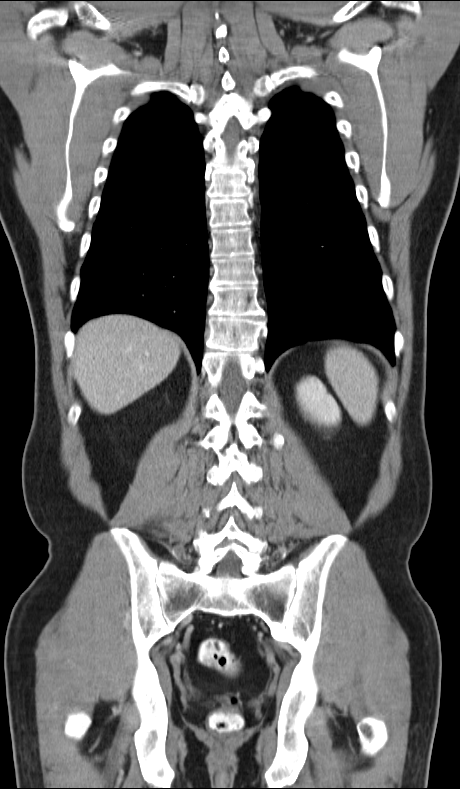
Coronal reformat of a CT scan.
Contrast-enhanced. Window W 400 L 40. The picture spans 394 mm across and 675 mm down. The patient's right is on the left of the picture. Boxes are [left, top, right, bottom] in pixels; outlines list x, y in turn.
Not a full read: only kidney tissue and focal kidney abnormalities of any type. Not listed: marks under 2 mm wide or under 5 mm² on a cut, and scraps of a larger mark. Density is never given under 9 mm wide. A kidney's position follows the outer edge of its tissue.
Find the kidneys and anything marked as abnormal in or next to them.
The right kidney is not seen on this cut. Left kidney [296, 375, 342, 428].
No focal abnormality is marked in the left kidney on this image.